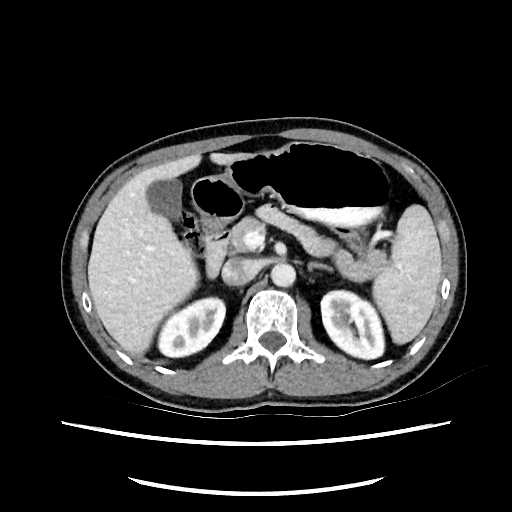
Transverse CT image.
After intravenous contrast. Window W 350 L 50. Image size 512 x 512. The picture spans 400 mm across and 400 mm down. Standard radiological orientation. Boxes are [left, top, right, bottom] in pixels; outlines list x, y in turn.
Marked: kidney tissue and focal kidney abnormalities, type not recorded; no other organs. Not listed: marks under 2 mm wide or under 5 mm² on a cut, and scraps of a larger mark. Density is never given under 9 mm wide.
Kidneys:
Right kidney tissue: outline [206, 298, 219, 298, 225, 305, 224, 321, 219, 332, 212, 342, 202, 350, 186, 358, 170, 358, 163, 354, 160, 350, 159, 339, 163, 328, 171, 316, 175, 312, 179, 311, 184, 307, 198, 300]; the slice crosses its upper pole. Left kidney tissue: outline [334, 290, 346, 290, 352, 292, 373, 306, 378, 314, 384, 334, 384, 352, 382, 355, 373, 360, 358, 359, 351, 356, 337, 346, 329, 336, 322, 321, 320, 303, 324, 296, 331, 293, 328, 291], cut through its upper pole.
No focal abnormality is marked in either kidney on this image.